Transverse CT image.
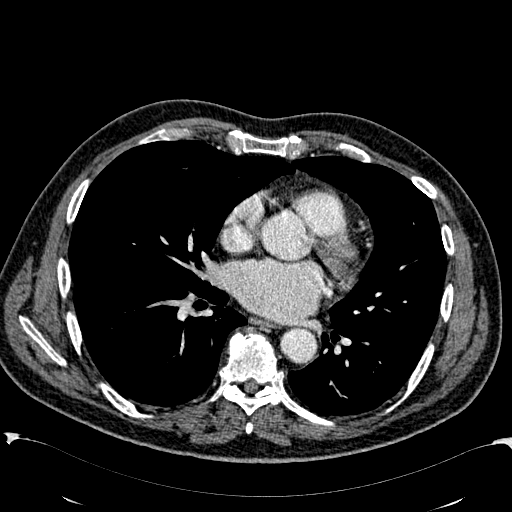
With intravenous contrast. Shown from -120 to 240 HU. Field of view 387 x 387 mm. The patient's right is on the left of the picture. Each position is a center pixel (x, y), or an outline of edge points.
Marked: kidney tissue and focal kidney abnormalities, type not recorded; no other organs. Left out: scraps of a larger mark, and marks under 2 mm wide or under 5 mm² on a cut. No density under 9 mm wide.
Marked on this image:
No kidney is on this slice, which lies roughly 10 cm above the level of the kidneys.